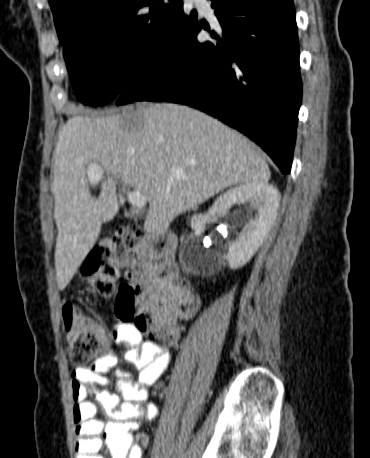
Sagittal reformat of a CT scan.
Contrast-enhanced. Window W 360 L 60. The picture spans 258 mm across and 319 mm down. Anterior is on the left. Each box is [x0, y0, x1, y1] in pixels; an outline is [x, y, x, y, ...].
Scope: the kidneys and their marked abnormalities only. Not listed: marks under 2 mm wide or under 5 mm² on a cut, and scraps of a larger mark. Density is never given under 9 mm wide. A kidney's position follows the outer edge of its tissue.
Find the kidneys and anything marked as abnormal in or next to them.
The right renal parenchyma is at [208, 181, 282, 271].
No focal abnormality is marked in the right kidney on this image.